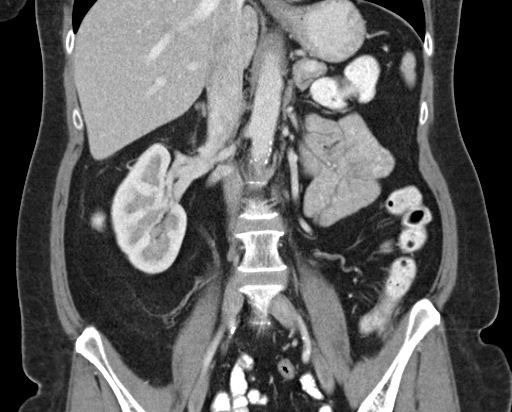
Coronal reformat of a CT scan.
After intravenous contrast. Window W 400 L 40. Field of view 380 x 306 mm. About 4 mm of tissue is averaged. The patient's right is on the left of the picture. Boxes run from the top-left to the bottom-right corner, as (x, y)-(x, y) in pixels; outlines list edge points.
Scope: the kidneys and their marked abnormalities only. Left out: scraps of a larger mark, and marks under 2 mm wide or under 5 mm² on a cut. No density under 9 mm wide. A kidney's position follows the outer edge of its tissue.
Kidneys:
Right kidney tissue: (108, 141)-(189, 276). The left kidney is not seen on this cut.
No abnormality is recorded in the right kidney on this cut.